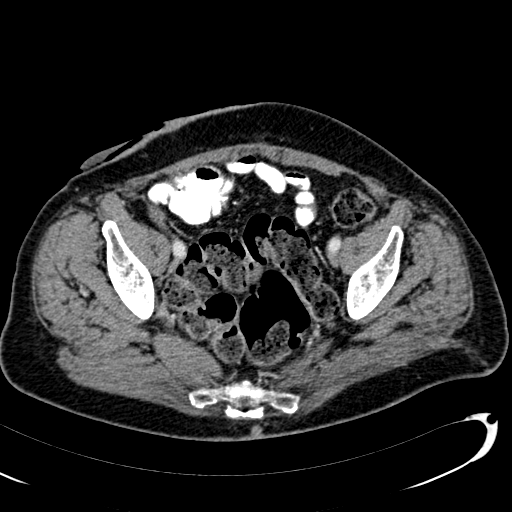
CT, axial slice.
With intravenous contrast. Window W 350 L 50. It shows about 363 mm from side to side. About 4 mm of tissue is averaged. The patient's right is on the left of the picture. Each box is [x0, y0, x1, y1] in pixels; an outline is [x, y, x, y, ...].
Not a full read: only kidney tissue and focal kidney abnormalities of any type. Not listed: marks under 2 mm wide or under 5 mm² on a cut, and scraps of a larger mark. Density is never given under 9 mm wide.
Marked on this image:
The slice lies below the level of the kidneys, by roughly 9 cm; no kidney tissue is cut.